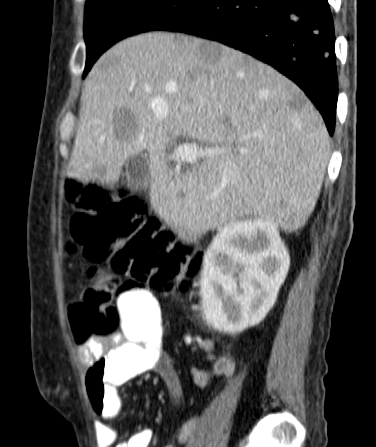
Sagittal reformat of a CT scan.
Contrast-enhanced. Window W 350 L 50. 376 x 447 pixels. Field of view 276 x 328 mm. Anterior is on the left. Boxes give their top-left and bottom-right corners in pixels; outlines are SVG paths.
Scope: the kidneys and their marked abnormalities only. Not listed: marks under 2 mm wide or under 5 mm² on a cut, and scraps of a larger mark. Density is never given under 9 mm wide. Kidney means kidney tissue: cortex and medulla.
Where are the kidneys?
Right kidney x1=199 y1=218 x2=292 y2=334.
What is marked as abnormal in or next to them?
The right kidney shows no marked lesion here.